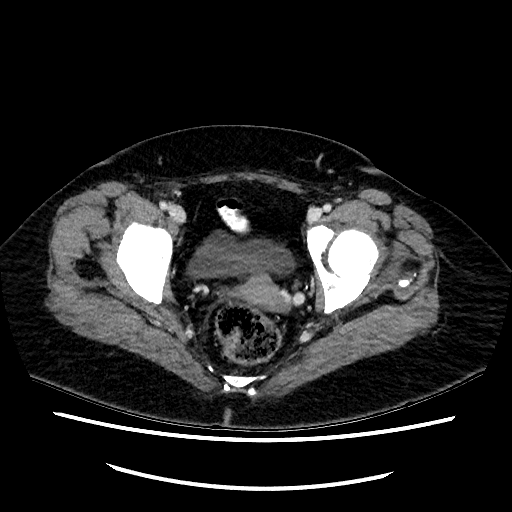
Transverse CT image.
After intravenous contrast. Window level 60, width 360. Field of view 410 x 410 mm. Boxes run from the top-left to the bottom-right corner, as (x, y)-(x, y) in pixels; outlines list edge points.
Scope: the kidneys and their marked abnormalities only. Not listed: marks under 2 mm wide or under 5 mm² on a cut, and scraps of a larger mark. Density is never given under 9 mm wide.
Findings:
No kidney is on this slice, which lies about 11 cm below the level of the kidneys.